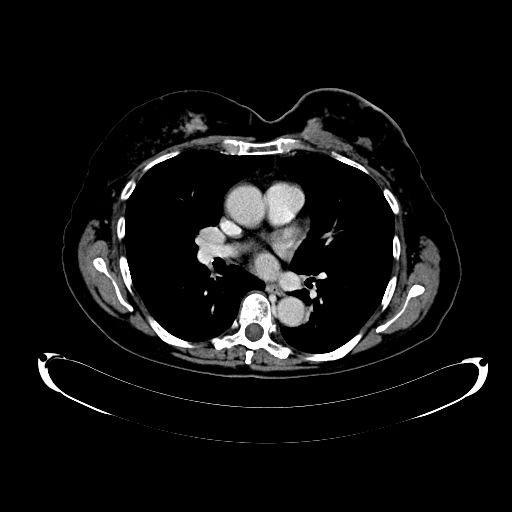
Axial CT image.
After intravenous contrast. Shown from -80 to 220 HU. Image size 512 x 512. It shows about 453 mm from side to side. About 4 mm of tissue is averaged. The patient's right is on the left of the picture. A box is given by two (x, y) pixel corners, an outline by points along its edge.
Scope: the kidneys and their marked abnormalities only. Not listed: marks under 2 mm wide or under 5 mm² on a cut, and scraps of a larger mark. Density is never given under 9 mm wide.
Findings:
No kidney is on this slice, which lies roughly 14 cm above the level of the kidneys.